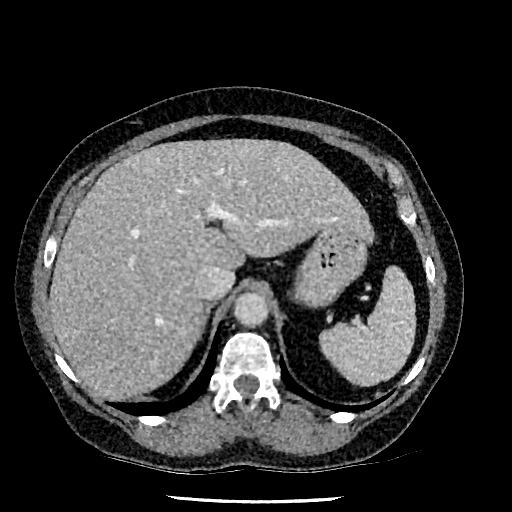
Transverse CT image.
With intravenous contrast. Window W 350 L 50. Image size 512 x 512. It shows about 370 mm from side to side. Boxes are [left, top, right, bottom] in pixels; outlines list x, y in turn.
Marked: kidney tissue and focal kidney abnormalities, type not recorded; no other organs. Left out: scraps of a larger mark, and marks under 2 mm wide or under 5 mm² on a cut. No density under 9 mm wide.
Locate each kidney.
This slice is less than 3 cm above the level of the kidneys and shows no kidney.
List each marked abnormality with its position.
None.